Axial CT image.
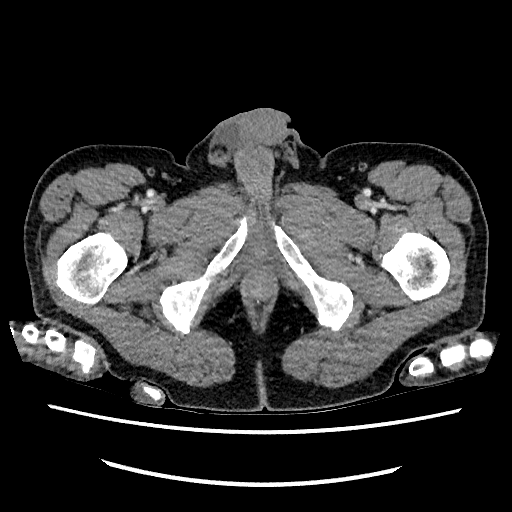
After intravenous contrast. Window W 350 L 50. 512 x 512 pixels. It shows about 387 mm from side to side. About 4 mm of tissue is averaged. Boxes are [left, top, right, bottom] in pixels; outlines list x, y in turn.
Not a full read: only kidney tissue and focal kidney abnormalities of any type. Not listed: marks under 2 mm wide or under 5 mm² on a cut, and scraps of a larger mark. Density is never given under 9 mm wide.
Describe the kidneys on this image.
The slice lies below the level of the kidney, by roughly 23 cm; no kidney tissue is cut.